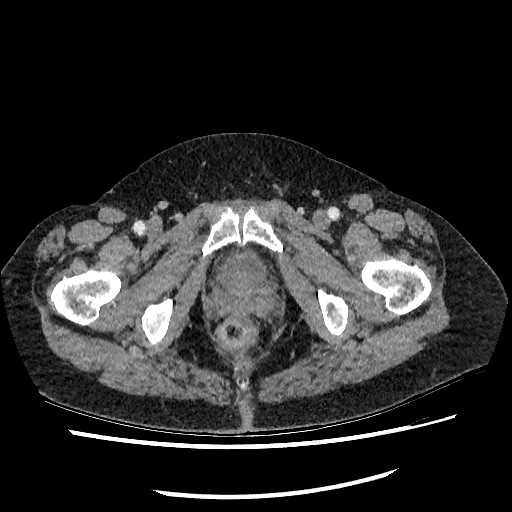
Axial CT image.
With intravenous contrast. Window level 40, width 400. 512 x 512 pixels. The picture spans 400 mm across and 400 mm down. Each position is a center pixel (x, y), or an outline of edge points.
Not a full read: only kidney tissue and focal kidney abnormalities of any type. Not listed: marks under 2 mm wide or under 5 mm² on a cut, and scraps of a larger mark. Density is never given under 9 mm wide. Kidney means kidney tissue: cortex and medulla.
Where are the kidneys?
The slice lies below the level of the kidneys, by about 16 cm; no kidney tissue is cut.
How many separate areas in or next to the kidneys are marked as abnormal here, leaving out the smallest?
None.